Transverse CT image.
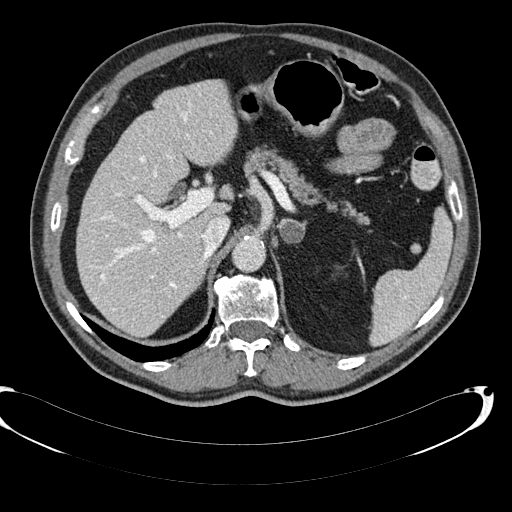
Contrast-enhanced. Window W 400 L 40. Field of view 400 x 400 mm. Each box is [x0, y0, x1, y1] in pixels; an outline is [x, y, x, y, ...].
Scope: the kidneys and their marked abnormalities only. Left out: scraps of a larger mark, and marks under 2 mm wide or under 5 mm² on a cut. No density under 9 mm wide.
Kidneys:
No kidney is on this slice, which lies less than 3 cm above the level of the kidney.